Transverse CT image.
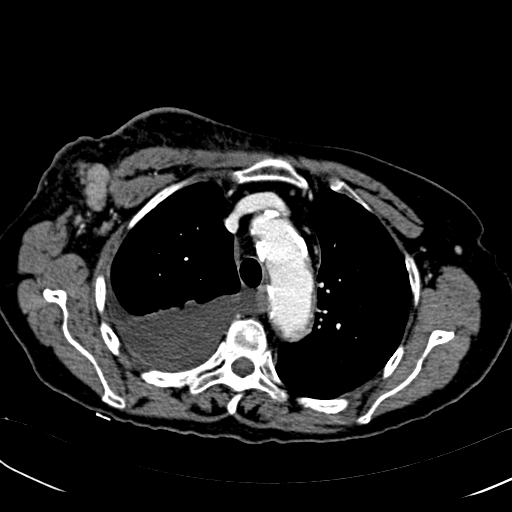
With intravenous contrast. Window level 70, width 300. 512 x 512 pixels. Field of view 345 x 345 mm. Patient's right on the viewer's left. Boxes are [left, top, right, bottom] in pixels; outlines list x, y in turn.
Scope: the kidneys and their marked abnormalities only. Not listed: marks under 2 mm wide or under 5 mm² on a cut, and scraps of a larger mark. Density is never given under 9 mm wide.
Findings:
The slice lies above the level of the kidney, by roughly 18 cm; no kidney tissue is cut.